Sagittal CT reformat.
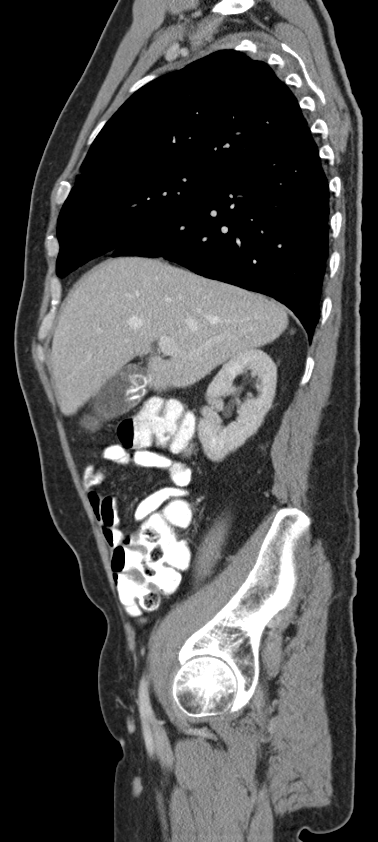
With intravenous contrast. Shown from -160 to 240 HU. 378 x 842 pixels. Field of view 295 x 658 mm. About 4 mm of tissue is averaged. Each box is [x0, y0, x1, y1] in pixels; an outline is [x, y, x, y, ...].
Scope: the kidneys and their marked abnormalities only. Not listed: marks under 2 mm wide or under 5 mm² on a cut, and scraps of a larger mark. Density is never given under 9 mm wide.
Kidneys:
Right kidney tissue: [196, 348, 279, 463].
No abnormality is recorded in the right kidney on this cut.